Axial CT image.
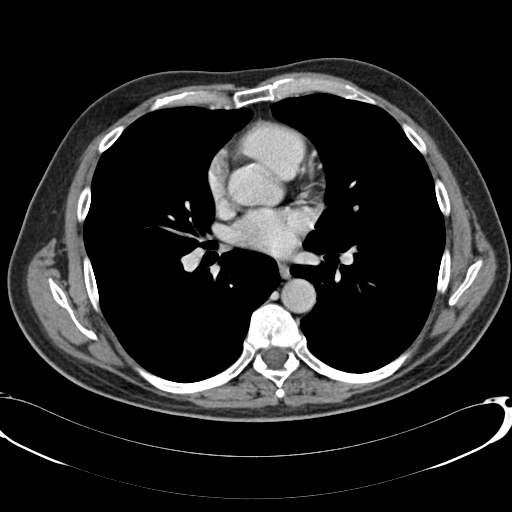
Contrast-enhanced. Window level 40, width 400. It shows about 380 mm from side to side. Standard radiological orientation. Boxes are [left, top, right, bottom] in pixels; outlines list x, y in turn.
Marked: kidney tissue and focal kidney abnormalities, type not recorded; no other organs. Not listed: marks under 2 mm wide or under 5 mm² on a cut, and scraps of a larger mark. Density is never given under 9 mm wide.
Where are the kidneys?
This slice is about 11 cm above the level of the kidneys and shows no kidney.
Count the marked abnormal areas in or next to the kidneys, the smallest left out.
None.